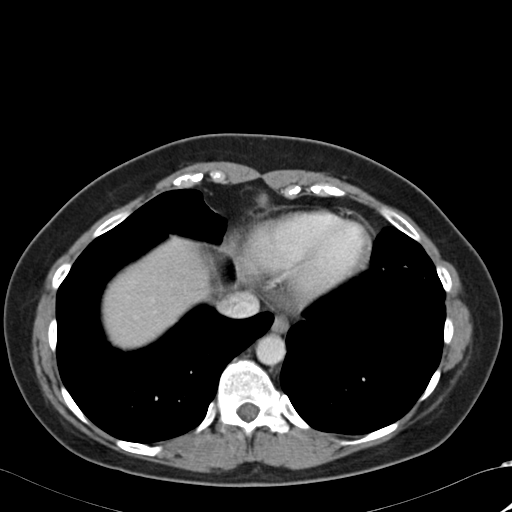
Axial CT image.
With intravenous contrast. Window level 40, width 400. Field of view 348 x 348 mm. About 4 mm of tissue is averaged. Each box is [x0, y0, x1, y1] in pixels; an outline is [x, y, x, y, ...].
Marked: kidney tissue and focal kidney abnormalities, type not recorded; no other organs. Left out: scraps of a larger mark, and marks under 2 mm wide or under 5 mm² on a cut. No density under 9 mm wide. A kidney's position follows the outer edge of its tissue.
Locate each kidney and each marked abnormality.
This slice is roughly 4 cm above the level of the kidneys and shows no kidney.